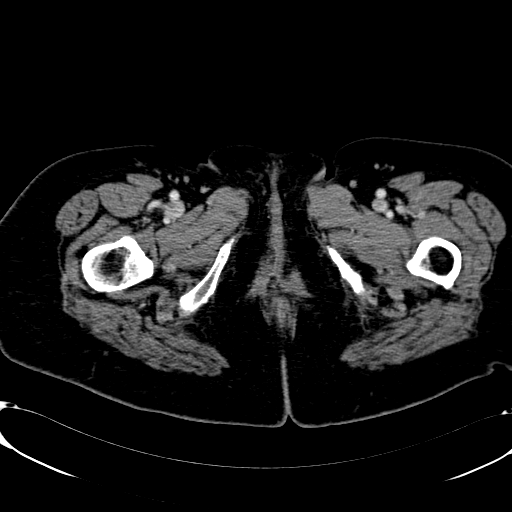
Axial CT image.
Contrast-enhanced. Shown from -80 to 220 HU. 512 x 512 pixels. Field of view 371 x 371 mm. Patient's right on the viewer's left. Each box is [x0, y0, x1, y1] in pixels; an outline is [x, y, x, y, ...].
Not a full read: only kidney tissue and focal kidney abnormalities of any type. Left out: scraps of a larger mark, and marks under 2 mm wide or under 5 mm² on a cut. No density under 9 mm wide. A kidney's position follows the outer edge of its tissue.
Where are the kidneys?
No kidney is on this slice, which lies roughly 23 cm below the level of the kidneys.
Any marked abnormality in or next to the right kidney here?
No.
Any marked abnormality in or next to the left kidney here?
No.